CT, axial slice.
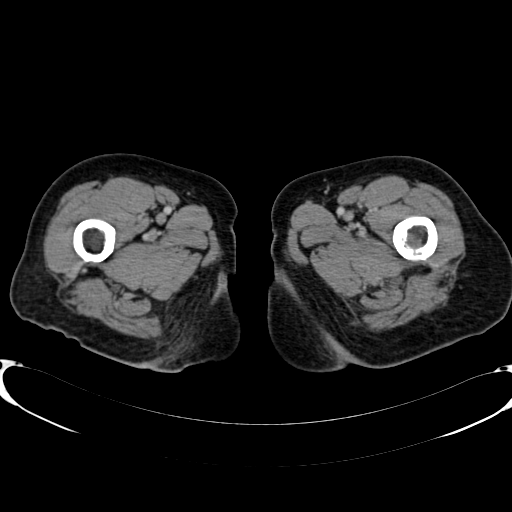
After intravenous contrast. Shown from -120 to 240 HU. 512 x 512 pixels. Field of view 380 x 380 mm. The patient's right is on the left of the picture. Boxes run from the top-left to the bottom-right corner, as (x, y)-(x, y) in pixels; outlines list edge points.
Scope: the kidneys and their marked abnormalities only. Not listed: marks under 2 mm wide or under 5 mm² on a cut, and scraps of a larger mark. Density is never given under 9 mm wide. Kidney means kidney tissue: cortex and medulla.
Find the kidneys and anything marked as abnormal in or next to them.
This slice is about 24 cm below the level of the kidneys and shows no kidney.